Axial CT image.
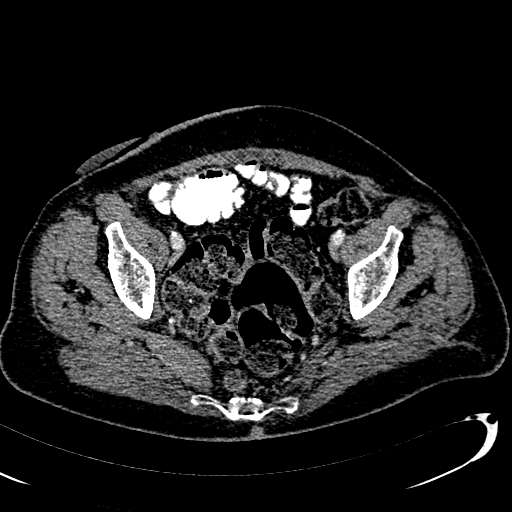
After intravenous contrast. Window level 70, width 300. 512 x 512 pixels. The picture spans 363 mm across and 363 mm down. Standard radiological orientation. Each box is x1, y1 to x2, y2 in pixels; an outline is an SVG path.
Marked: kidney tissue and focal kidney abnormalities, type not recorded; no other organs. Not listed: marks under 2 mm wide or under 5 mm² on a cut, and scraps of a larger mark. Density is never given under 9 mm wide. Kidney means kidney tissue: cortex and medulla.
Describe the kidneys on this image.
This slice is about 9 cm below the level of the kidneys and shows no kidney.